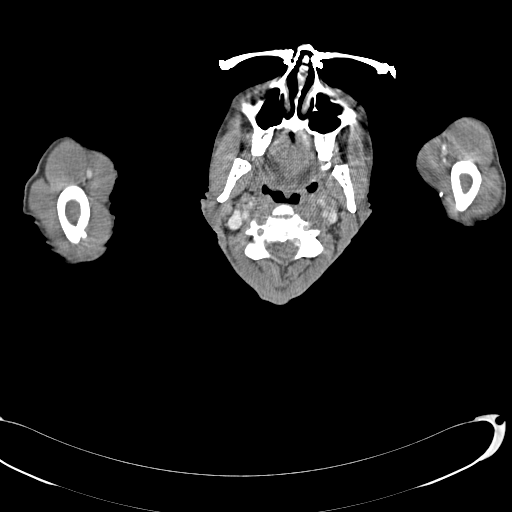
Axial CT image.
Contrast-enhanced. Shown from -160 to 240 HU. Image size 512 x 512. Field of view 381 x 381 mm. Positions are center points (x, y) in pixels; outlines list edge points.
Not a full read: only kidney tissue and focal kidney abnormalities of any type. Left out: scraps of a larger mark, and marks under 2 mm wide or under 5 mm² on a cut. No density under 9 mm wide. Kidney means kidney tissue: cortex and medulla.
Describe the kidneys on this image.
This slice is roughly 41 cm above the level of the kidney and shows no kidney.